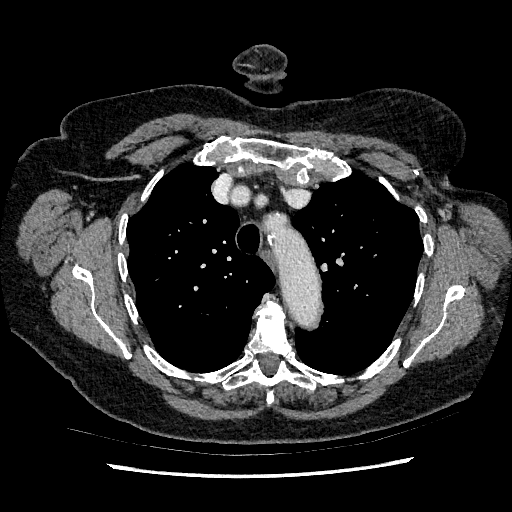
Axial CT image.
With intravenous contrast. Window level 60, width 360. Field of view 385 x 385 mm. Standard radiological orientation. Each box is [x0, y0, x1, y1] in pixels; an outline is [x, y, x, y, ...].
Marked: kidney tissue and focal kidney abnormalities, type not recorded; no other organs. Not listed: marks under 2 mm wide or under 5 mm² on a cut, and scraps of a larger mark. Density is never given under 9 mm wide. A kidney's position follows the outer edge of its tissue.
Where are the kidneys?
The slice lies above the level of the kidneys, by about 14 cm; no kidney tissue is cut.
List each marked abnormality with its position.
None.